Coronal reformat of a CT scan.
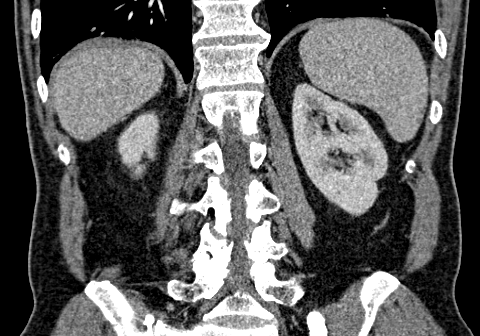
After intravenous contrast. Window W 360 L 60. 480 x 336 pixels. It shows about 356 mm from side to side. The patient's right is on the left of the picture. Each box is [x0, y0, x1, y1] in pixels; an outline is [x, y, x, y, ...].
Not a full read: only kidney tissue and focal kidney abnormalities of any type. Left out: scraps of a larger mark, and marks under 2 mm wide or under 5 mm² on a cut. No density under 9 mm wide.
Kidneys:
Right kidney tissue: [116, 111, 161, 166]. Left kidney tissue: [290, 82, 390, 216].
No focal abnormality is marked in either kidney on this image.